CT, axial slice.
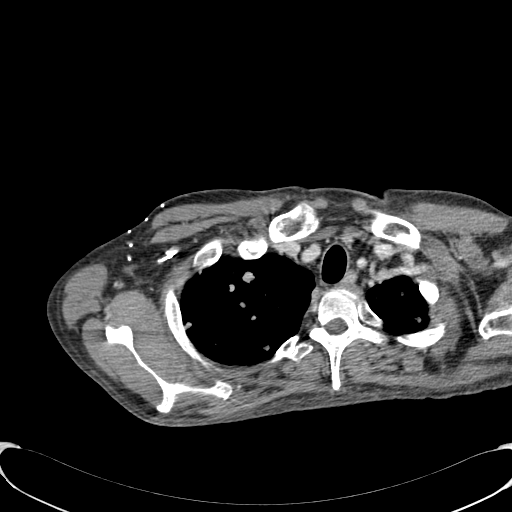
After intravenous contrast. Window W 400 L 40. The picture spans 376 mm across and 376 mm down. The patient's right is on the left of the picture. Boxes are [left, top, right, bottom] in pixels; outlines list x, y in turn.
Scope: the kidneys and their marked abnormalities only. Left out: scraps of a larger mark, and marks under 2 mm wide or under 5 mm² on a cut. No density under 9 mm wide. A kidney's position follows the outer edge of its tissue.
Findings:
No kidney is on this slice, which lies about 24 cm above the level of the kidneys.